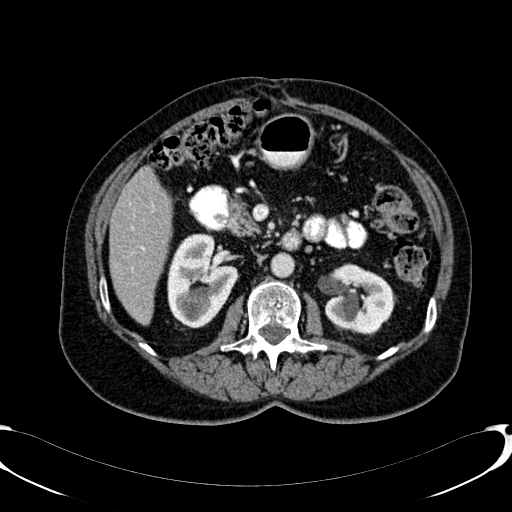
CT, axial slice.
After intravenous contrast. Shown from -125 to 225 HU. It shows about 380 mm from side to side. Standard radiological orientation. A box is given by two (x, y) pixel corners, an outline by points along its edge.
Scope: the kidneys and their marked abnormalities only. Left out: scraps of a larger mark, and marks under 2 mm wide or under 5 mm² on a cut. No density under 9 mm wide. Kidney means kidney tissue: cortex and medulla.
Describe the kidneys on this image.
The right renal parenchyma is at (166, 234)-(240, 330). Left kidney tissue: outline (346, 264) (356, 265) (357, 267) (364, 269) (365, 271) (372, 272) (373, 274) (380, 276) (388, 283) (388, 285) (391, 287) (392, 293) (394, 294) (394, 308) (392, 310) (392, 313) (387, 321) (375, 333) (362, 334) (357, 333) (356, 331) (342, 329) (341, 327) (338, 327) (331, 322) (326, 315) (327, 302) (331, 298) (334, 298) (335, 296) (344, 296) (343, 306) (345, 320) (347, 322) (352, 322) (355, 320) (360, 309) (364, 306) (365, 300) (368, 298) (368, 293) (365, 291) (363, 287) (351, 284) (342, 284) (339, 280) (333, 279) (335, 269) (343, 267).
The right kidney has a focal lesion of 15 x 14 mm, posterior part, at (184, 300)-(202, 322); average density 20 HU, hypodense to the adjacent parenchyma (90 HU). Focal lesion of the left kidney, posteromedial part, 22 x 14 mm, at (342, 292)-(361, 323); attenuation near 10 HU, close to water in density, darker than the nearby kidney tissue (about 145 HU).
Impression: two marked focal lesions on this image, the largest 22 x 14 mm on the left.